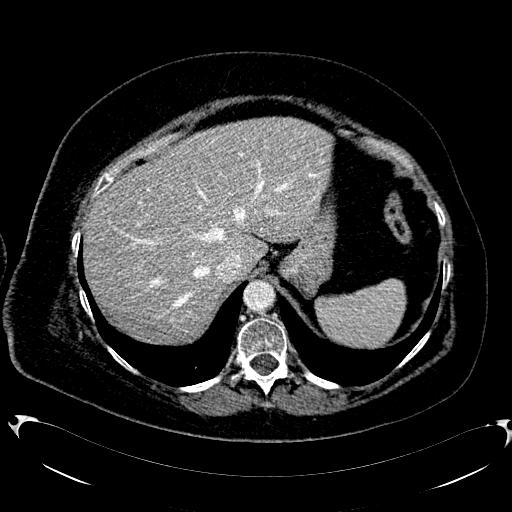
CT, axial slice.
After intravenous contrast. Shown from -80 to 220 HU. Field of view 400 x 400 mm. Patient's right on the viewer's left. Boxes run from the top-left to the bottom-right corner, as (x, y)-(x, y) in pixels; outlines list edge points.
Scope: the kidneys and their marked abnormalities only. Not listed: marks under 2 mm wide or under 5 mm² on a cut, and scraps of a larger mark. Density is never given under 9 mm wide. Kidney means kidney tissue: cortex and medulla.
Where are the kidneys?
No kidney is on this slice, which lies about 4 cm above the level of the kidneys.
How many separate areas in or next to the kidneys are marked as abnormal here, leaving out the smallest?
None.